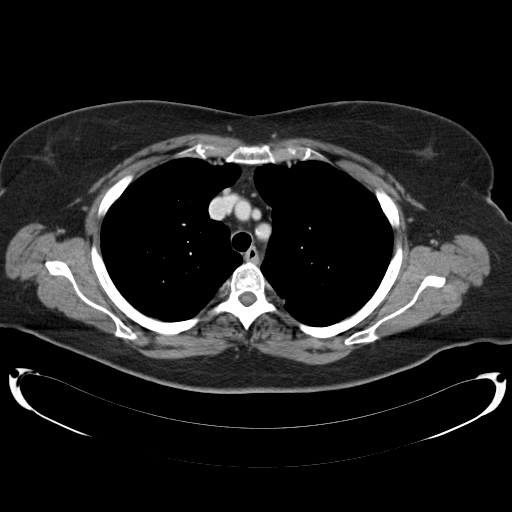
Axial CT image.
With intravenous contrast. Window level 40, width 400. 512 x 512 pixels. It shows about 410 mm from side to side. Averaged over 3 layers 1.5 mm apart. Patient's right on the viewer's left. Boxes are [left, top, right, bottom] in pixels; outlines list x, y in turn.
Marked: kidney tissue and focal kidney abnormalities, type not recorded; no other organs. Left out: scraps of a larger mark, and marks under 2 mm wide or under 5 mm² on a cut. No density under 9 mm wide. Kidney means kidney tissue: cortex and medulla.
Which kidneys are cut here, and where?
This slice is about 27 cm above the level of the kidney and shows no kidney.
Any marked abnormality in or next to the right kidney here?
No.
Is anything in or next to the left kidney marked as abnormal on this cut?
No.